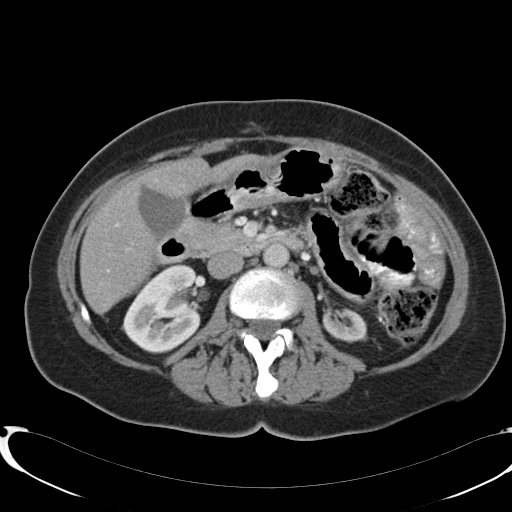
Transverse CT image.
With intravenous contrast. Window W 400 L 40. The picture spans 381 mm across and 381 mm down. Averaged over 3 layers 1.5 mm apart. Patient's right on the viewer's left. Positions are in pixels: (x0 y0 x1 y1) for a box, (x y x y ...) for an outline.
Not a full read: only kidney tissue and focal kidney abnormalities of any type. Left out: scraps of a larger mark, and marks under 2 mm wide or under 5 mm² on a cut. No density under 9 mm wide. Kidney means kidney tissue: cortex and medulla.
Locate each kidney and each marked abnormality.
Right kidney (121 263 202 354), cut through its interpolar region. Left kidney tissue: (321 307 369 343), cut through its lower pole.
No abnormality is recorded in either kidney on this cut.